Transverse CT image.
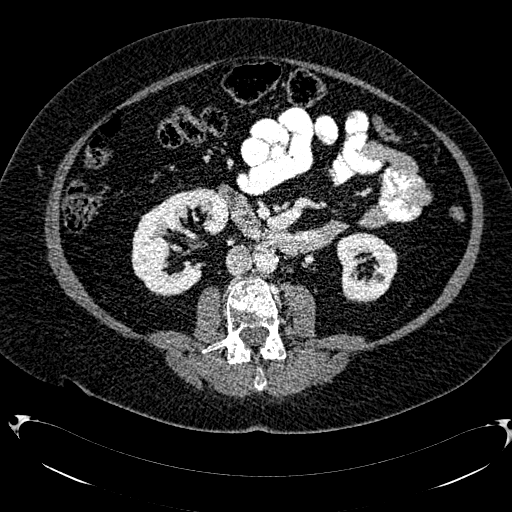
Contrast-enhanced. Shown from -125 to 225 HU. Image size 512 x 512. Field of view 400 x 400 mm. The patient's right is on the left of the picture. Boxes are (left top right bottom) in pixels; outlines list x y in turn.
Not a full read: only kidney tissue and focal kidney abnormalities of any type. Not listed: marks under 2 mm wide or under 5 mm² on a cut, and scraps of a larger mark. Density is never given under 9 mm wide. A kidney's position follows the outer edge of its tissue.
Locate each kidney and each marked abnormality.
Right kidney (130 188 230 297). Left kidney (335 232 399 303).
Focal lesion of the left kidney, posterolateral part, 8 mm, at (375 272 386 284).
No focal lesion is recorded in the right kidney on this cut.